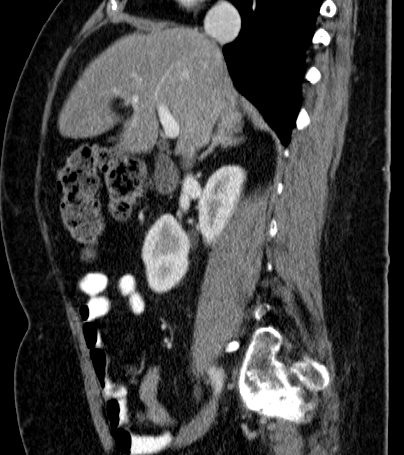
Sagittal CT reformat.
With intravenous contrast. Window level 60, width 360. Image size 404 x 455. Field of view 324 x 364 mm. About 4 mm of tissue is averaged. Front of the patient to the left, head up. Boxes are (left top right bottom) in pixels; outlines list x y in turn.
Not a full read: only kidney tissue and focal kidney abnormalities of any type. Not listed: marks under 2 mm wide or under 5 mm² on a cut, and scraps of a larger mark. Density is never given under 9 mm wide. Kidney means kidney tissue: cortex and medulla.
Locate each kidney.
Right kidney tissue: in two parts, outline (165 215 173 216 174 221 182 229 184 235 187 237 188 257 187 268 180 279 169 290 165 292 159 292 153 289 148 279 143 250 144 243 146 241 146 235) and outline (225 165 238 165 240 167 241 194 234 205 231 216 227 223 220 230 214 240 212 242 208 242 203 234 199 214 204 195 204 188 215 172).
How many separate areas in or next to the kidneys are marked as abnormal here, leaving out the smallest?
None.
No focal abnormality is marked in the right kidney on this image.